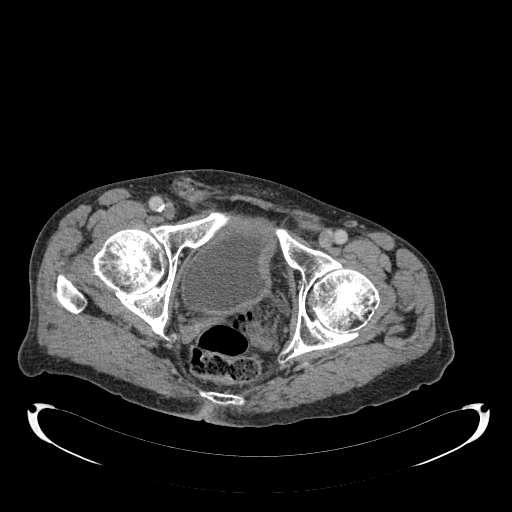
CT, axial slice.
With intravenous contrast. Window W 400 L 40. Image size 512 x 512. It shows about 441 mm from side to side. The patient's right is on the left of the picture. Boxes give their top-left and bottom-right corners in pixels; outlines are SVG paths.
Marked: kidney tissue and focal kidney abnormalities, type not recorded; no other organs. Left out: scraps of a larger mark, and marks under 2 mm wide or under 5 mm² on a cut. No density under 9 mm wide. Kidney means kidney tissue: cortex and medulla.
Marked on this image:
No kidney is on this slice, which lies roughly 13 cm below the level of the kidneys.